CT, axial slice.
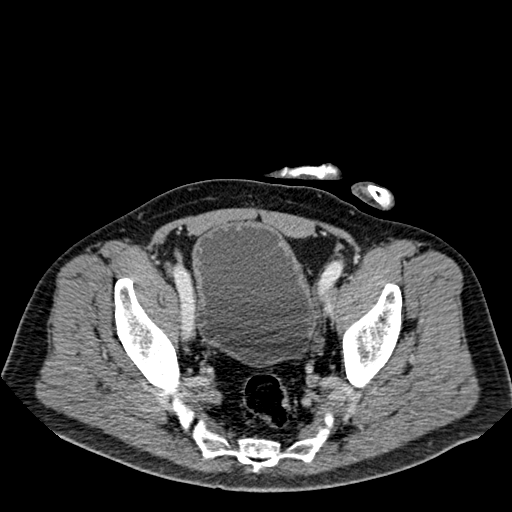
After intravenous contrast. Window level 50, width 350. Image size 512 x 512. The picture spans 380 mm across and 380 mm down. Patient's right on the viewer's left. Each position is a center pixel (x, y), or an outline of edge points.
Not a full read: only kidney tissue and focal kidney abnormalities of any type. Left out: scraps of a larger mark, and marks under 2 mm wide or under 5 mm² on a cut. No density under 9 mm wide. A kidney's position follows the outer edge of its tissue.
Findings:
No kidney is on this slice, which lies about 12 cm below the level of the kidney.